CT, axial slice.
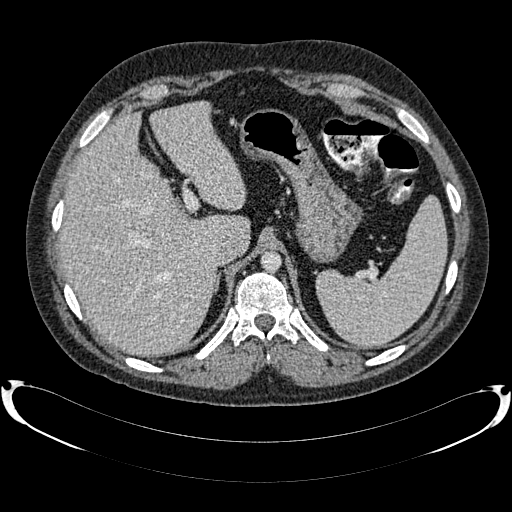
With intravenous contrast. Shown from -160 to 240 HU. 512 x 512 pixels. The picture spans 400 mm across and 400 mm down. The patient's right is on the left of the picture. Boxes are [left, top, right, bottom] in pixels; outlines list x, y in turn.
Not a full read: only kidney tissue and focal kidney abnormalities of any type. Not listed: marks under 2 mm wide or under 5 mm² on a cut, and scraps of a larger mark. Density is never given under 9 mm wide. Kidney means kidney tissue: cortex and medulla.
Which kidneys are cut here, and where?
The slice lies above the level of the kidneys, by roughly 3 cm; no kidney tissue is cut.
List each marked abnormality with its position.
None.